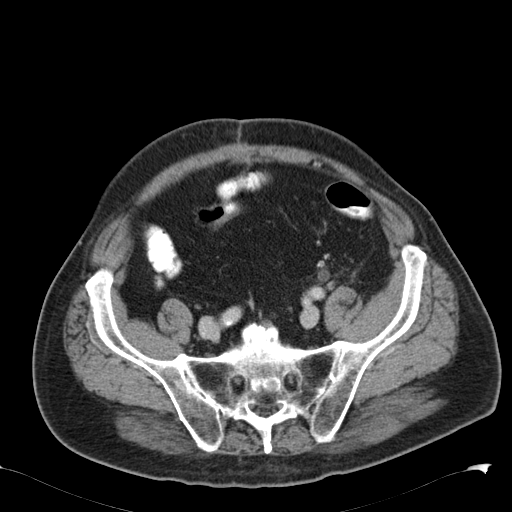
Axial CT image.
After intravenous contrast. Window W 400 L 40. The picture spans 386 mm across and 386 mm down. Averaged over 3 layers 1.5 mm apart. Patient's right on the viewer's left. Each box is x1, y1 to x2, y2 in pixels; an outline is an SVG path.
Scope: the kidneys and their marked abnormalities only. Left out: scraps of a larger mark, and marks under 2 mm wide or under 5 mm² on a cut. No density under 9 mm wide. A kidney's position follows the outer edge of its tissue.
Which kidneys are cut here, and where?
The slice lies below the level of the kidney, by roughly 6 cm; no kidney tissue is cut.
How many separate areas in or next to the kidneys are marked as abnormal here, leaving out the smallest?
None.